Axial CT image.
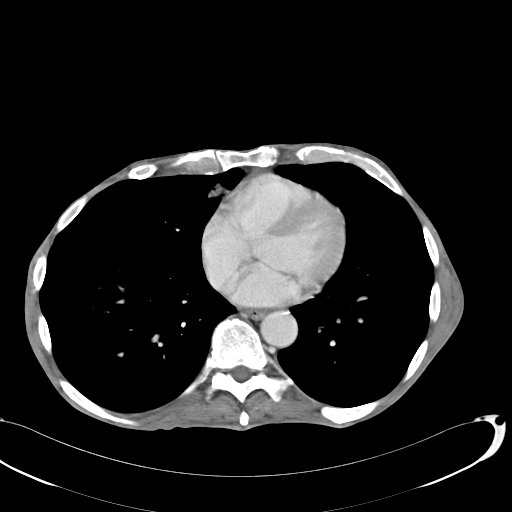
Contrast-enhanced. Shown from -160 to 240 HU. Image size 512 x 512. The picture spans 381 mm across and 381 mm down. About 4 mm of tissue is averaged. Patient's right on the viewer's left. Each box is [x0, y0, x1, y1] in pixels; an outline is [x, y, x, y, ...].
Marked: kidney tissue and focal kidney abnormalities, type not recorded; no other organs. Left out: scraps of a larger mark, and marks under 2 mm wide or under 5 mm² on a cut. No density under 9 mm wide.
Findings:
This slice is about 14 cm above the level of the kidney and shows no kidney.